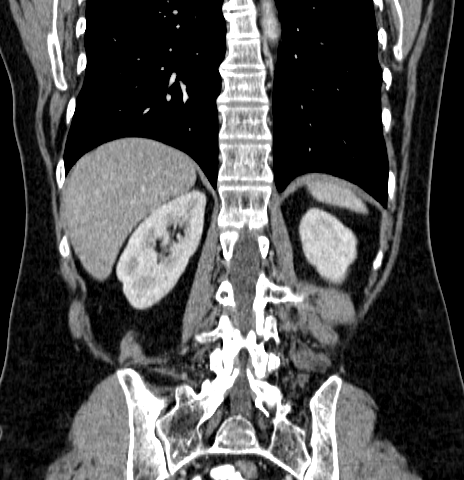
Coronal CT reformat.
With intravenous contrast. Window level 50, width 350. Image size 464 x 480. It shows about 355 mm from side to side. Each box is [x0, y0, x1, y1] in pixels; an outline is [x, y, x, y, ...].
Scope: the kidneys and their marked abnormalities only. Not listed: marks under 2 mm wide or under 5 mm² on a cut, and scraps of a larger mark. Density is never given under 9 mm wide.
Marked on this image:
Right kidney [114, 188, 208, 310]. The left renal parenchyma is at [298, 206, 359, 284].
No focal abnormality is marked in either kidney on this image.